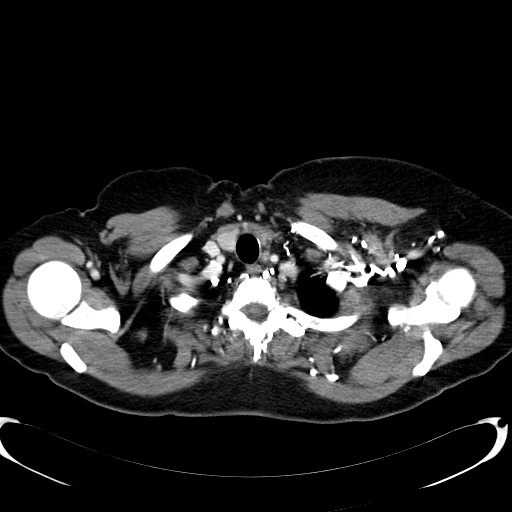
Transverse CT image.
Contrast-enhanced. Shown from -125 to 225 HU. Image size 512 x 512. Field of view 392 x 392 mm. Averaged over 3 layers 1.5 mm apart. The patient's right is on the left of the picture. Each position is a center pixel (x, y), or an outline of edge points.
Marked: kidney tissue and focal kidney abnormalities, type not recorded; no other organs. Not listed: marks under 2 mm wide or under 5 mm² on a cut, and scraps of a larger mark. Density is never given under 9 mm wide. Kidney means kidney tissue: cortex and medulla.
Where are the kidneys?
No kidney is on this slice, which lies roughly 27 cm above the level of the kidneys.
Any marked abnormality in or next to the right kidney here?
No.
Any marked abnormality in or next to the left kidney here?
No.